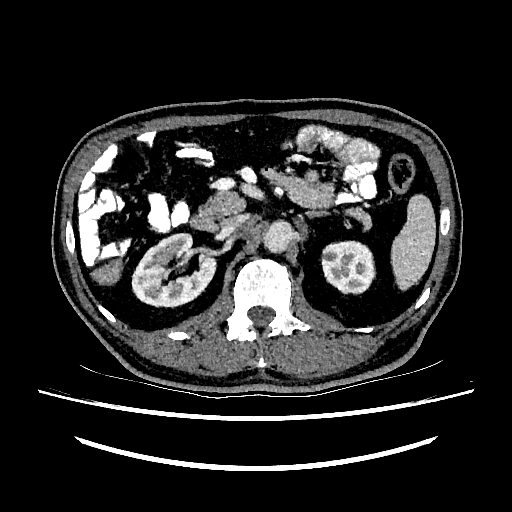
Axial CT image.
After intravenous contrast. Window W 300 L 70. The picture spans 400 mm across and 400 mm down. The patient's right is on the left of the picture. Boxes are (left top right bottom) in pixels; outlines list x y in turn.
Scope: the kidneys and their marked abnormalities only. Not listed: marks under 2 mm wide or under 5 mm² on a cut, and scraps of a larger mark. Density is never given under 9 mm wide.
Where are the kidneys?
Right kidney (130 231 218 310), cut through its interpolar region. The left renal parenchyma is at (320 239 378 296), at the level of its upper pole.
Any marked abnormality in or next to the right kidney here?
No. The right kidney shows no marked abnormality here.
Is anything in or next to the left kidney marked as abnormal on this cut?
No. No abnormality is recorded in the left kidney on this cut.